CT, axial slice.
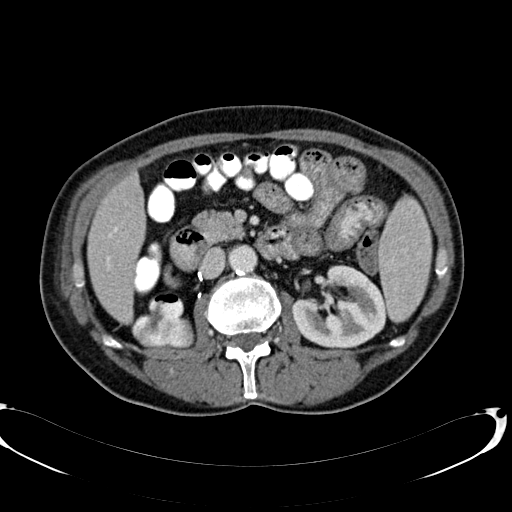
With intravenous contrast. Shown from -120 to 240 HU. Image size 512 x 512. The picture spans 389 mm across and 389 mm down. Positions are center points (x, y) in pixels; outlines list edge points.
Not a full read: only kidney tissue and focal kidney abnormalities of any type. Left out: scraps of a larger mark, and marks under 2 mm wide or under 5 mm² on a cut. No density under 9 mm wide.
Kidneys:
The right kidney is absent. Left kidney tissue: outline (333, 266) (353, 267) (354, 269) (362, 272) (367, 278) (369, 278) (382, 294) (387, 313) (386, 322) (384, 323) (383, 329) (378, 334) (376, 334) (371, 340) (364, 342) (361, 345) (348, 347) (347, 349) (342, 349) (341, 347) (322, 346) (308, 340) (300, 332) (293, 314) (293, 305) (296, 301) (315, 300) (318, 304) (318, 310) (320, 311) (320, 314) (325, 319) (329, 315) (337, 316) (340, 313) (338, 312) (337, 308) (338, 301) (353, 299) (350, 297) (349, 291) (345, 287) (330, 284) (328, 271) (330, 267), cut through its mid portion.